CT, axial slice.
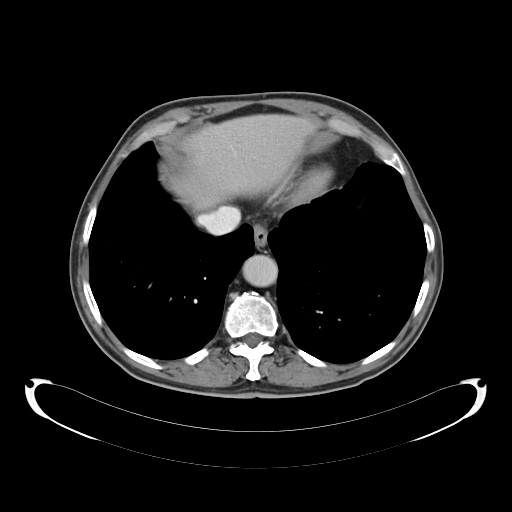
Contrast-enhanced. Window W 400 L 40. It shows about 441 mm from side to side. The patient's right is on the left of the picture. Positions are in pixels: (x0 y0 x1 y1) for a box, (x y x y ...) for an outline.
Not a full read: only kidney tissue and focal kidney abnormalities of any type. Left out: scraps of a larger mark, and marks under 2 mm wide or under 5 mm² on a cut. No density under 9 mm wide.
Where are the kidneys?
This slice is about 4 cm above the level of the kidneys and shows no kidney.
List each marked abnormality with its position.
None.